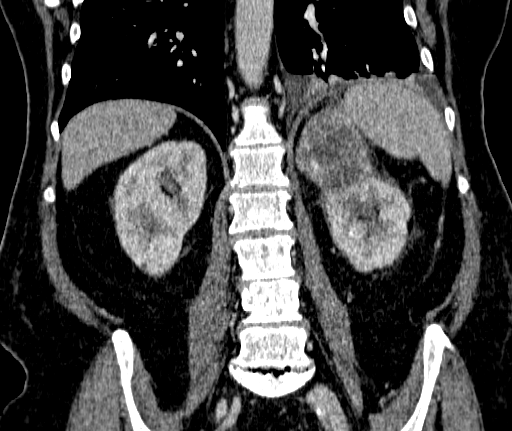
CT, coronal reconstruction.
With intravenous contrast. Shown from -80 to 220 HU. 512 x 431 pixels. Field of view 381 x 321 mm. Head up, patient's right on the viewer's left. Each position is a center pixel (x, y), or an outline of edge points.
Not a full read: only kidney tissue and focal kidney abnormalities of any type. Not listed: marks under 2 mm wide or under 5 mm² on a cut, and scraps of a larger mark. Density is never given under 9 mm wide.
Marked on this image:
Right kidney tissue: outline (173, 139) (178, 141) (182, 141) (184, 139) (189, 141) (194, 141) (203, 149) (203, 152) (206, 156) (206, 193) (204, 195) (204, 202) (202, 209) (200, 211) (200, 216) (195, 224) (185, 233) (180, 256) (171, 270) (163, 276) (149, 276) (146, 272) (138, 268) (121, 244) (120, 237) (117, 232) (116, 215) (114, 213) (114, 194) (116, 192) (116, 188) (121, 175) (135, 161) (137, 161) (150, 149) (157, 145) (160, 145) (164, 141) (171, 141). Left kidney tissue: outline (369, 177) (378, 177) (380, 179) (383, 179) (388, 185) (400, 190) (406, 199) (410, 202) (411, 218) (407, 225) (407, 242) (398, 260) (387, 268) (378, 268) (374, 272) (359, 272) (353, 267) (343, 253) (336, 246) (335, 241) (332, 238) (331, 231) (329, 229) (324, 208) (326, 202) (329, 200) (327, 199) (328, 195) (332, 193) (338, 193) (343, 189) (348, 189) (349, 189) (347, 186) (352, 183) (359, 181) (361, 179) (367, 179).
- Focal abnormality of the right kidney, at center (145, 266); smaller than 5 mm in this plane.
- 65 mm mass next to the left kidney, outline (327, 107) (348, 111) (360, 131) (360, 134) (363, 139) (365, 156) (368, 162) (360, 173) (344, 189) (337, 194) (331, 194) (325, 191) (316, 181) (305, 148) (302, 143) (305, 126) (316, 113); more likely arising from the adrenal gland than from the kidney; mean about 50 HU, darker than the nearby kidney tissue (about 95 HU).